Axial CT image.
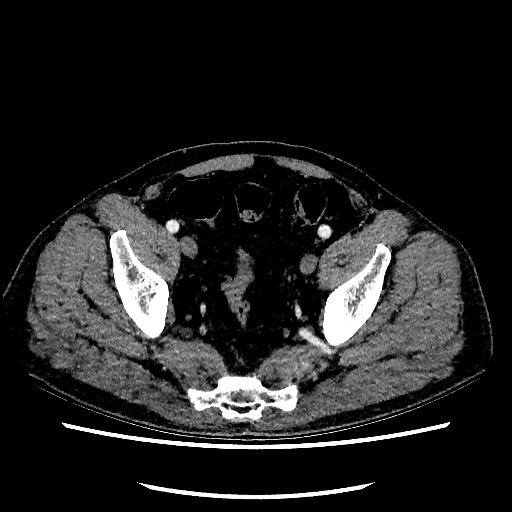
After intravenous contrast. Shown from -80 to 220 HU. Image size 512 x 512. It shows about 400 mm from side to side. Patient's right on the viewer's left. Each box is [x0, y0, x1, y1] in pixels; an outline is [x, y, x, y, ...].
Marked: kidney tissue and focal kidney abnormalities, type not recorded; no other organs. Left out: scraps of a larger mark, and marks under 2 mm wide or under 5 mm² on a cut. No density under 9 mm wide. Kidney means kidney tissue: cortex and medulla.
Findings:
This slice is about 13 cm below the level of the kidneys and shows no kidney.